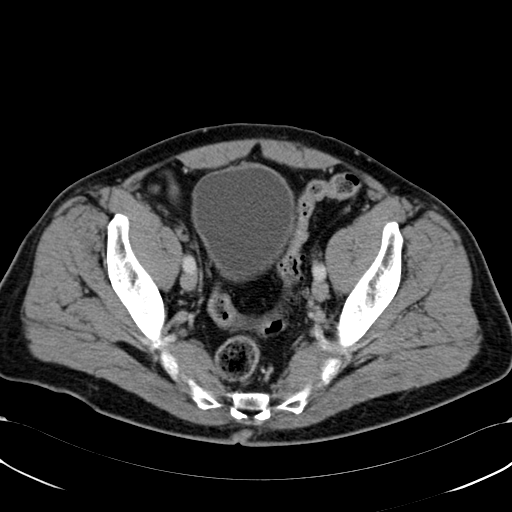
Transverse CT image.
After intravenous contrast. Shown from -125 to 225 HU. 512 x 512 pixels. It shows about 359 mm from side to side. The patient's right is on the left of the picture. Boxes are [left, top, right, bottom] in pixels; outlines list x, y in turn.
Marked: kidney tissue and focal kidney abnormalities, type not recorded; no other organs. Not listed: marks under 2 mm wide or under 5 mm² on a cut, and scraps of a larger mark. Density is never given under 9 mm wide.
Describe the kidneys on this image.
The slice lies below the level of the kidneys, by roughly 11 cm; no kidney tissue is cut.